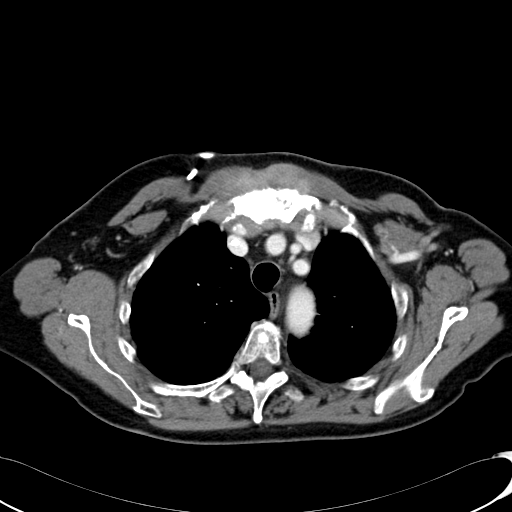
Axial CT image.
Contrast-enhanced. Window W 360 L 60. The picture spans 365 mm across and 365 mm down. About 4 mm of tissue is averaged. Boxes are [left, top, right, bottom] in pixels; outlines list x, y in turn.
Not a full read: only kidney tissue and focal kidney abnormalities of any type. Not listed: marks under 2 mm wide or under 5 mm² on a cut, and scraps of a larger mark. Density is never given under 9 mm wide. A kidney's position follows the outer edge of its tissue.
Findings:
This slice is about 19 cm above the level of the kidneys and shows no kidney.